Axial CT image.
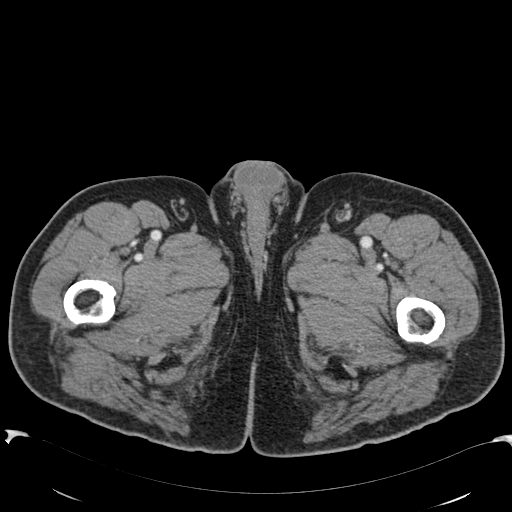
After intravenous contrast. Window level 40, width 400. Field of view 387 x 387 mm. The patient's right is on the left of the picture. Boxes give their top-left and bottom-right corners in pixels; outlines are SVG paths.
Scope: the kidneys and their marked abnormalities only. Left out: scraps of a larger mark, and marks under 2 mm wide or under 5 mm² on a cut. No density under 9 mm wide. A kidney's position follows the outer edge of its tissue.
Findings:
The slice lies below the level of the kidneys, by about 26 cm; no kidney tissue is cut.